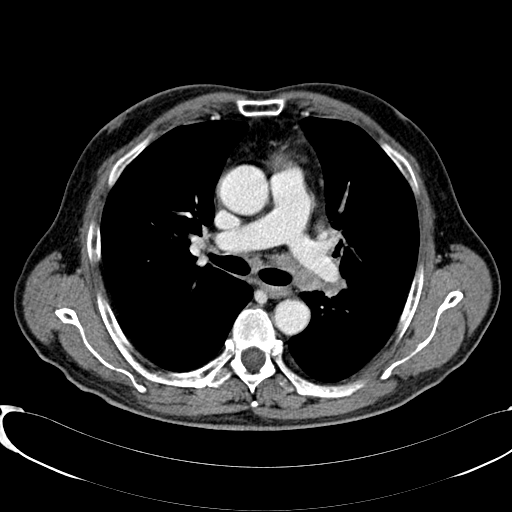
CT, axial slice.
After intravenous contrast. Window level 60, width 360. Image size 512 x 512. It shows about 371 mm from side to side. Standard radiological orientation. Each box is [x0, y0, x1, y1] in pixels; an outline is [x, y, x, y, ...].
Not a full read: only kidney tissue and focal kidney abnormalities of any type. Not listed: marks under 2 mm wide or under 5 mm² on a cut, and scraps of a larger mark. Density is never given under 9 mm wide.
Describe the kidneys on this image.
The slice lies above the level of the kidneys, by roughly 15 cm; no kidney tissue is cut.